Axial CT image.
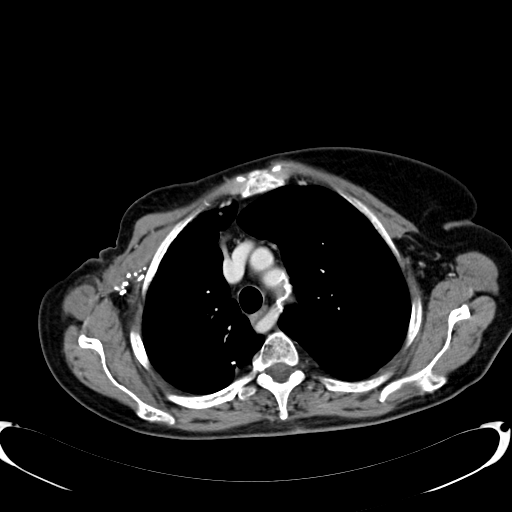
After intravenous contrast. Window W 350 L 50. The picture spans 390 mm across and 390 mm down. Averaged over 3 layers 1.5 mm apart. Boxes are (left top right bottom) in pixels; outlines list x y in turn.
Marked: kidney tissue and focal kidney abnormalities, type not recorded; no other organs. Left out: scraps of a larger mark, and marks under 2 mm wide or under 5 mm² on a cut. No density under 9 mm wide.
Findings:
No kidney is on this slice, which lies roughly 21 cm above the level of the kidney.